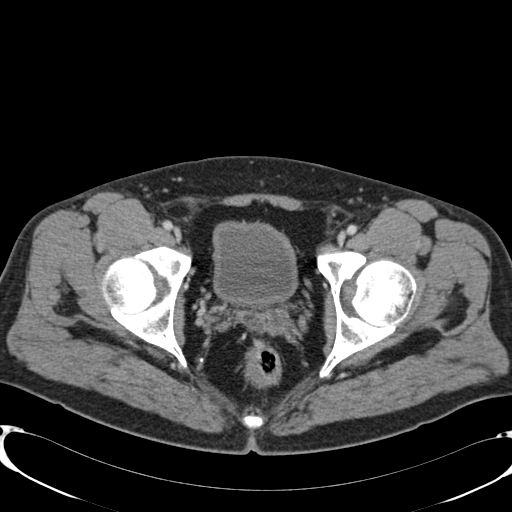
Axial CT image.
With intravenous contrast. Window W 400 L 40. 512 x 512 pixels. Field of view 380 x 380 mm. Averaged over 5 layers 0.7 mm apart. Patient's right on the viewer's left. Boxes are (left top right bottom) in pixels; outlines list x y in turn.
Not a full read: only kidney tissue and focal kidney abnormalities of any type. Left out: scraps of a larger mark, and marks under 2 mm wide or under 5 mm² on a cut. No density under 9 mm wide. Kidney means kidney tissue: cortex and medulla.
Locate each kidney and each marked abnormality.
No kidney is on this slice, which lies roughly 21 cm below the level of the kidneys.